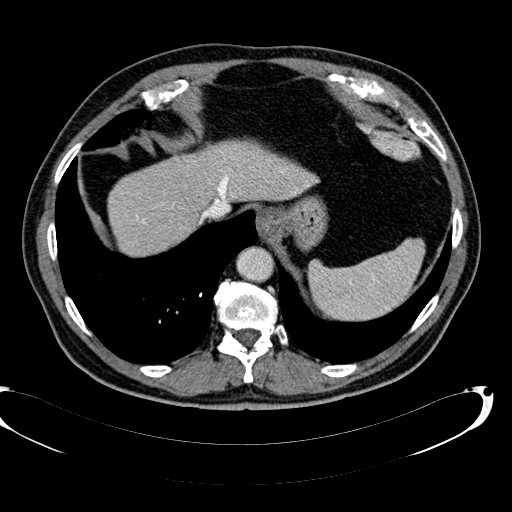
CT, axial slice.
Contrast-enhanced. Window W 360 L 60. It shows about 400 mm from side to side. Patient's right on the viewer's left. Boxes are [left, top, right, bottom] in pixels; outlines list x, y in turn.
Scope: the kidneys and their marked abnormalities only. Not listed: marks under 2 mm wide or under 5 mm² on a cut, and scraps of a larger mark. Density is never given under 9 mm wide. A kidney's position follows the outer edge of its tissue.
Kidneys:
The slice lies above the level of the kidney, by about 6 cm; no kidney tissue is cut.